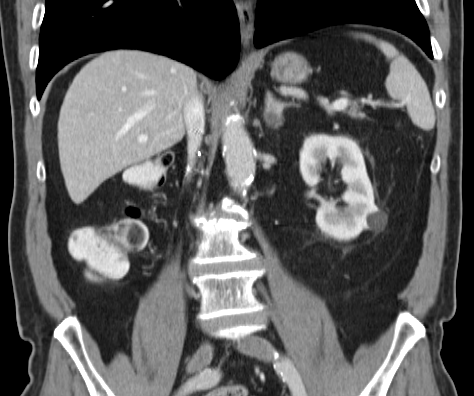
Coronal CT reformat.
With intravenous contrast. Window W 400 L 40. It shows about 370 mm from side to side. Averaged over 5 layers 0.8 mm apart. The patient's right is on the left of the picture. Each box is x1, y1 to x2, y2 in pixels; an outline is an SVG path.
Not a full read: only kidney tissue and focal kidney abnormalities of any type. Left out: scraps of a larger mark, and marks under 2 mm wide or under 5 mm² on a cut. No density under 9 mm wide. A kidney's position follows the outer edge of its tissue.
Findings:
There is no right kidney. Left kidney tissue: outline M312 134H326L329 136H348L356 142L361 148L363 158L365 160L366 170L374 190V201L378 209L367 216V222L370 230L365 229L358 236L351 240H337L326 235L320 230L316 221L317 209L322 200L334 203L339 208H343L346 205L344 197L346 193L347 185L342 178V165L337 160L331 161L328 159L322 163L319 168L320 182L315 187H310L307 185L302 177L299 160L303 144L306 138Z.
- Lesion of the left kidney, lateral part, 18 x 17 mm, at x1=365 y1=208 x2=389 y2=233; attenuation near 0 HU, near water density.